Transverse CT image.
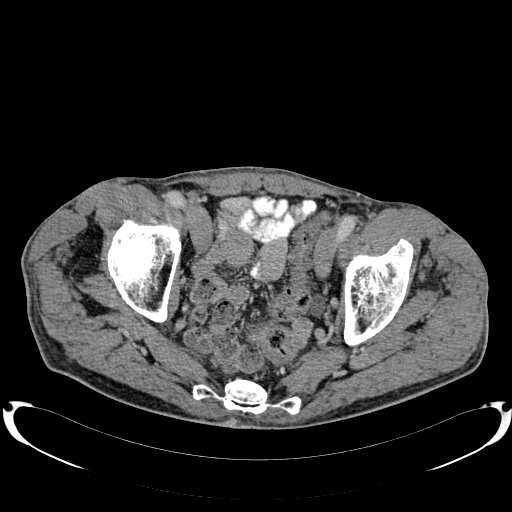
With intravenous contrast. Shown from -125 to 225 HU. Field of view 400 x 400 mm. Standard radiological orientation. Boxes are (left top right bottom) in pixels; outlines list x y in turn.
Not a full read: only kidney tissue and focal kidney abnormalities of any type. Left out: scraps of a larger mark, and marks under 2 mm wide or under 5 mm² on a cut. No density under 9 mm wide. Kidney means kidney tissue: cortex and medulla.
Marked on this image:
This slice is roughly 11 cm below the level of the kidneys and shows no kidney.